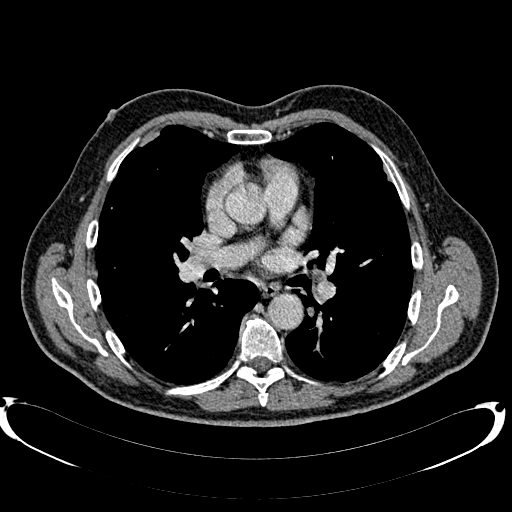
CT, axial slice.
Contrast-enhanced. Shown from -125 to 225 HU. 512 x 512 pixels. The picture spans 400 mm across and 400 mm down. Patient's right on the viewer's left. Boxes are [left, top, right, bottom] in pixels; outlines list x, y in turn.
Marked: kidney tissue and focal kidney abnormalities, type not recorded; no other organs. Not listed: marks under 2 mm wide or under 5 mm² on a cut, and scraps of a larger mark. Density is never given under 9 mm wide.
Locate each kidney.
No kidney is on this slice, which lies roughly 12 cm above the level of the kidneys.
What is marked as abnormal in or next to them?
None.